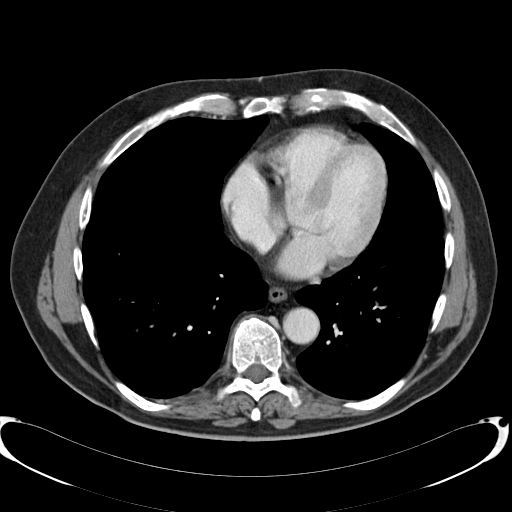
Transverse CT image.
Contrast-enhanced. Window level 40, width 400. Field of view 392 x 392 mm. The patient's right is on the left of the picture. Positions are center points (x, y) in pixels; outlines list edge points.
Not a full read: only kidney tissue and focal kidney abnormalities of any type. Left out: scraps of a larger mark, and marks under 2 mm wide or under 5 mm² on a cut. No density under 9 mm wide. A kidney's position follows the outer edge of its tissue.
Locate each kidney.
No kidney is on this slice, which lies about 9 cm above the level of the kidneys.
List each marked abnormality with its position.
None.